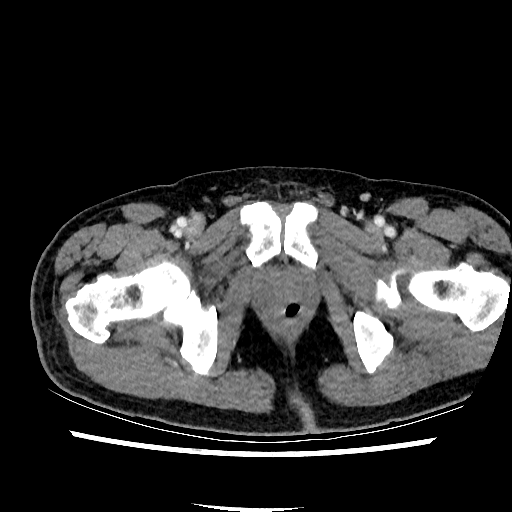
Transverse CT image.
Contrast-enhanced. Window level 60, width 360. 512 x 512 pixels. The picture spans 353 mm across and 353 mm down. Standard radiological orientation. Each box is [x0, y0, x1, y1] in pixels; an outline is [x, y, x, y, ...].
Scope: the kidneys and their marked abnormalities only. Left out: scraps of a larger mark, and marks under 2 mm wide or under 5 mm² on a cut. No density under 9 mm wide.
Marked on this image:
The slice lies below the level of the kidneys, by about 21 cm; no kidney tissue is cut.